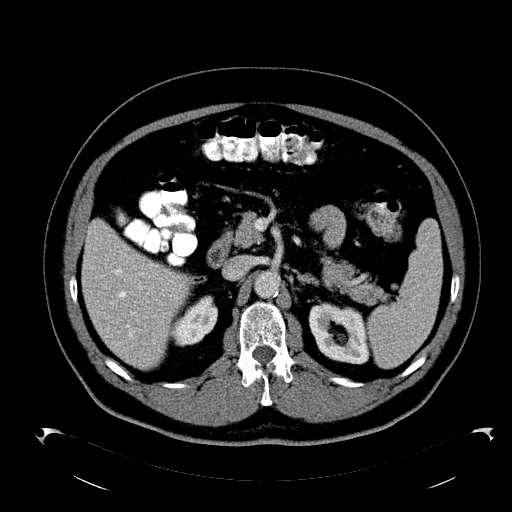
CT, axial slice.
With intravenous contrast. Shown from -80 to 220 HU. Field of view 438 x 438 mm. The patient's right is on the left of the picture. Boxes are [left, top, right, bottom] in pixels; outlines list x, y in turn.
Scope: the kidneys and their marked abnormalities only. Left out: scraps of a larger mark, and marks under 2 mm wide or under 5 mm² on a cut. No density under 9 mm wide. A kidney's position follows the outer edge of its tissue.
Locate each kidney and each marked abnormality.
Right kidney tissue: outline [207, 297, 212, 297, 214, 299, 216, 307, 218, 308, 218, 319, 216, 325, 210, 331, 205, 333, 203, 337, 197, 342, 175, 343, 174, 329, 176, 322, 185, 316, 192, 306, 194, 306, 199, 301]; the slice crosses its upper pole. Left kidney tissue: outline [319, 305, 330, 305, 341, 309, 354, 309, 360, 313, 368, 350, 368, 358, 365, 363, 362, 365, 355, 365, 350, 362, 341, 362, 334, 360, 323, 353, 318, 346, 318, 343, 313, 335, 311, 328, 309, 327, 309, 313, 311, 311, 311, 308, 313, 306], cut through its upper pole.
No focal abnormality is marked in either kidney on this image.